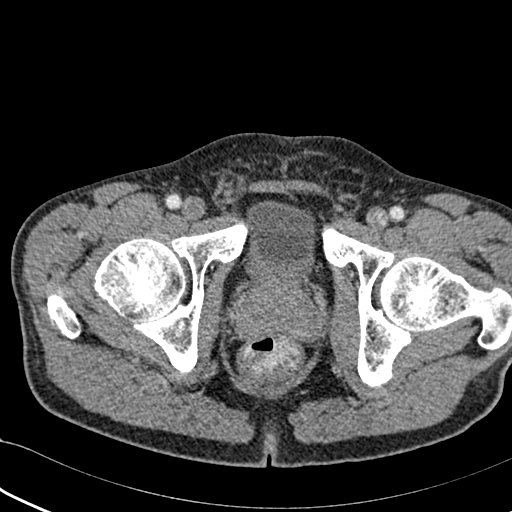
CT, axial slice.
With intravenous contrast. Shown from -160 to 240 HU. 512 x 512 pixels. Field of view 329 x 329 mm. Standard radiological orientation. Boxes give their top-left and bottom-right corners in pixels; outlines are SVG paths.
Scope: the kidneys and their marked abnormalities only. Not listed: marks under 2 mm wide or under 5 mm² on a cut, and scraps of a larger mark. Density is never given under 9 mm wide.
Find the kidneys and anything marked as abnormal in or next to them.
No kidney is on this slice, which lies roughly 19 cm below the level of the kidney.